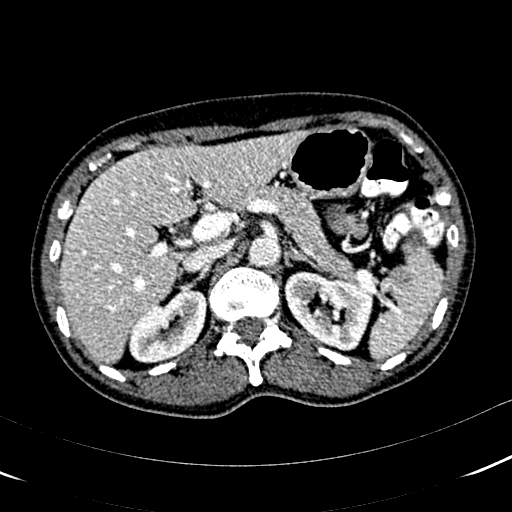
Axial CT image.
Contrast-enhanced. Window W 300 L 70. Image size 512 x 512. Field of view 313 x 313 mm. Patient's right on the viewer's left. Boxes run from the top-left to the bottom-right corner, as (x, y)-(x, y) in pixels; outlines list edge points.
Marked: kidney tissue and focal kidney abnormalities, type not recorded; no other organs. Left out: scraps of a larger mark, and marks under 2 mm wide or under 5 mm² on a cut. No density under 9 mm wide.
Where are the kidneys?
Right kidney tissue: outline (185, 291) (200, 293) (203, 297) (205, 296) (206, 299) (205, 322) (195, 343) (186, 352) (179, 356) (174, 356) (172, 359) (159, 361) (159, 363) (143, 363) (137, 360) (131, 352) (131, 334) (137, 321) (149, 310) (159, 308) (163, 305) (168, 304) (170, 300) (178, 294) (181, 294), cut through its upper pole. Left kidney tissue: outline (300, 272) (316, 273) (317, 275) (321, 275) (323, 278) (326, 278) (330, 281) (345, 281) (346, 283) (355, 283) (356, 285) (363, 286) (373, 296) (373, 306) (371, 307) (370, 319) (368, 320) (368, 324) (366, 325) (362, 339) (358, 343) (357, 347) (353, 348) (354, 350) (339, 350) (338, 347) (334, 347) (333, 345) (329, 345) (325, 342) (322, 342) (310, 333) (305, 327) (301, 326) (298, 320) (294, 317) (286, 299) (285, 285) (286, 281) (291, 275).
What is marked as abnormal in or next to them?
No lesion is recorded in the right kidney on this cut.